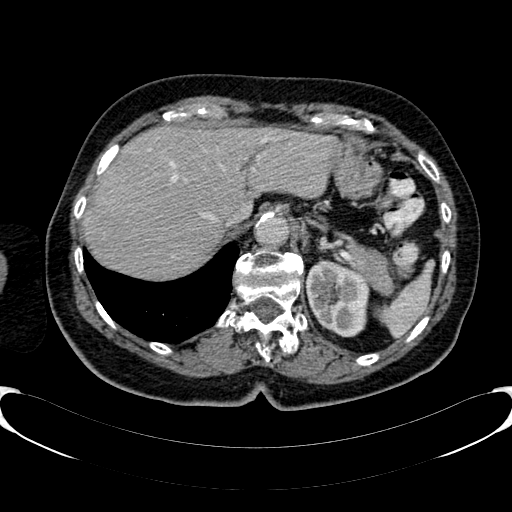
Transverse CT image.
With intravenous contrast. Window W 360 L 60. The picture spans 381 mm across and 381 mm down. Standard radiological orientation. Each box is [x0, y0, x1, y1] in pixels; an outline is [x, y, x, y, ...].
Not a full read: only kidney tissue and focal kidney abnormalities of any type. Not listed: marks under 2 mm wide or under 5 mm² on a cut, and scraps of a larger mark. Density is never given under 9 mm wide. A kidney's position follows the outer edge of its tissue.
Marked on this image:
No right kidney on this image. The left renal parenchyma is at [304, 260, 370, 339], at the level of its upper pole.